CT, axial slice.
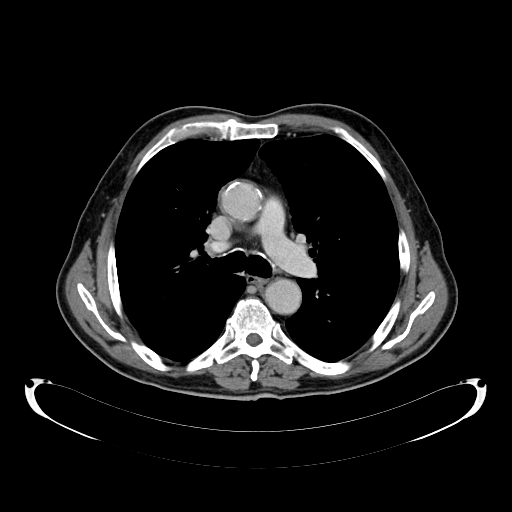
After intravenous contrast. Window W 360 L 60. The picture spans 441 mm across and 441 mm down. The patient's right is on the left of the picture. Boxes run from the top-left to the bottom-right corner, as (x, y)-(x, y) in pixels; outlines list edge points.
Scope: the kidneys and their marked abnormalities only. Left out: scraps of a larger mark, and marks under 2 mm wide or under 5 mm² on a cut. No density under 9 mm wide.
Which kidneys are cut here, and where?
The slice lies above the level of the kidneys, by about 15 cm; no kidney tissue is cut.
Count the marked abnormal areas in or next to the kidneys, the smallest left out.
None.